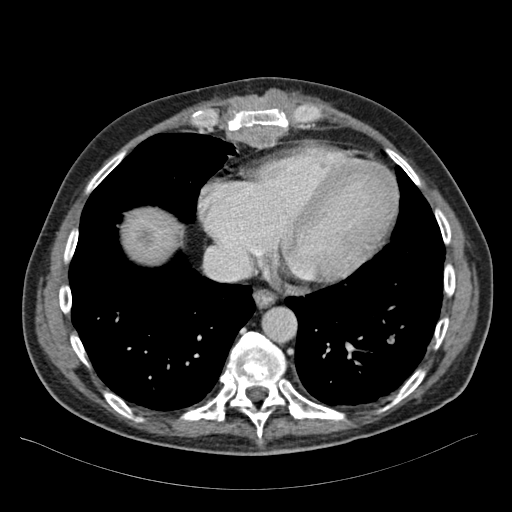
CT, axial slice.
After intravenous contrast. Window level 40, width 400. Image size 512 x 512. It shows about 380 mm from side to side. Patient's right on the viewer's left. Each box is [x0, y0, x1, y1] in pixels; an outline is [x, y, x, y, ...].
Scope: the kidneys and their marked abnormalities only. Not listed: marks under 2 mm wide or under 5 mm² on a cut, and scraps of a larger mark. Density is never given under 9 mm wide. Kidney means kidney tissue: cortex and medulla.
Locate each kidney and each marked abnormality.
The slice lies above the level of the kidneys, by roughly 7 cm; no kidney tissue is cut.